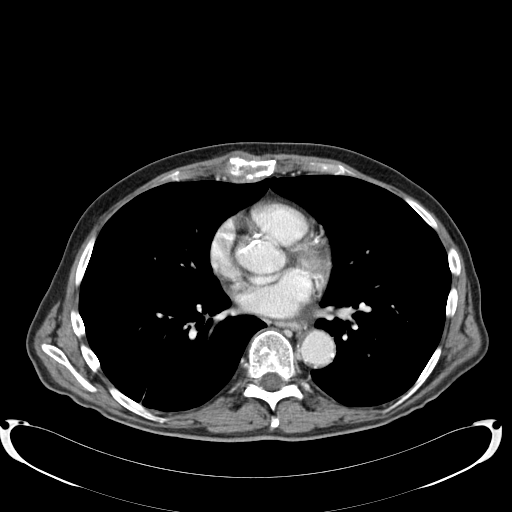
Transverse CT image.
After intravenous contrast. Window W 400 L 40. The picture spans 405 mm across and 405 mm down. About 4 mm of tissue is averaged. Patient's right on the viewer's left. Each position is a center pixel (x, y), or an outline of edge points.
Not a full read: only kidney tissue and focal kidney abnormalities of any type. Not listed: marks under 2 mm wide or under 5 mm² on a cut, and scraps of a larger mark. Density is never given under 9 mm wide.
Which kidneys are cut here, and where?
This slice is roughly 13 cm above the level of the kidney and shows no kidney.
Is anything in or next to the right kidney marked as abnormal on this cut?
No.
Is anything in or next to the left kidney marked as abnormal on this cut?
No.